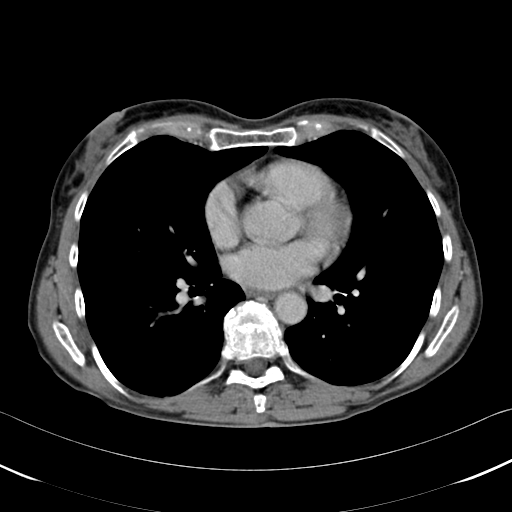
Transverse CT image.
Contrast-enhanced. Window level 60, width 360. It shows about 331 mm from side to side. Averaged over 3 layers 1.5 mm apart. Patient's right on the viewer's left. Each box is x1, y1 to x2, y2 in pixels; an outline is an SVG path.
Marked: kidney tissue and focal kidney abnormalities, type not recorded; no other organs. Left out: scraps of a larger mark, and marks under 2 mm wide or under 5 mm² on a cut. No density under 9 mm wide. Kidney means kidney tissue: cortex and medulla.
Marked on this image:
This slice is roughly 11 cm above the level of the kidneys and shows no kidney.